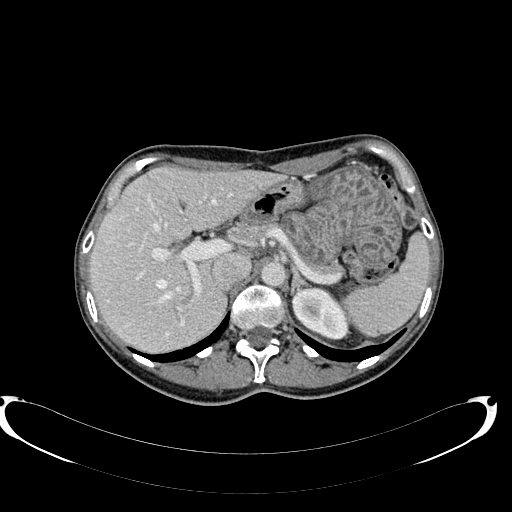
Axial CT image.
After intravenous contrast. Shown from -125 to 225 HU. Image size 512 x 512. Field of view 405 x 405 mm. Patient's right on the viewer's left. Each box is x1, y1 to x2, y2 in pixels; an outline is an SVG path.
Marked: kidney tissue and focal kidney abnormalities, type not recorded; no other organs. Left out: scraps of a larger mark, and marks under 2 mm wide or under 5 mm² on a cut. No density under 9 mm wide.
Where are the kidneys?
The right kidney is not seen on this cut. Left kidney x1=291 y1=287 x2=349 y2=340; the slice crosses its upper third.
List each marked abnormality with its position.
No lesion is recorded in the left kidney on this cut.